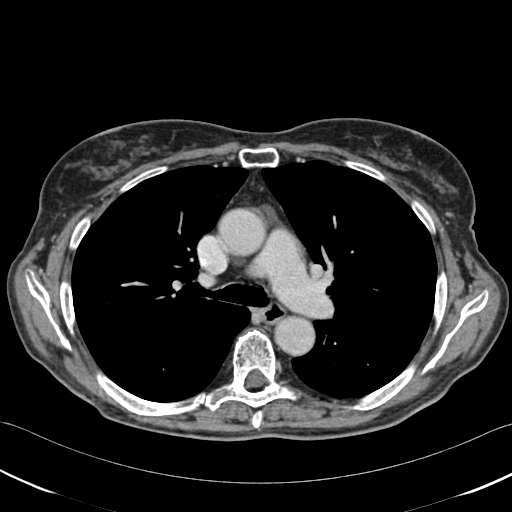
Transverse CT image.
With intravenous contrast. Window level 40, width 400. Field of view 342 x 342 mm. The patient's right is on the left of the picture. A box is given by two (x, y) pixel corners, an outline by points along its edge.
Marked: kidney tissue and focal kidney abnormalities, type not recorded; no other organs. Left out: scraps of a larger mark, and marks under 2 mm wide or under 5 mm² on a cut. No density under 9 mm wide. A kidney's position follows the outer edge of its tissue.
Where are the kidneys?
This slice is roughly 16 cm above the level of the kidneys and shows no kidney.
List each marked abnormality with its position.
None.